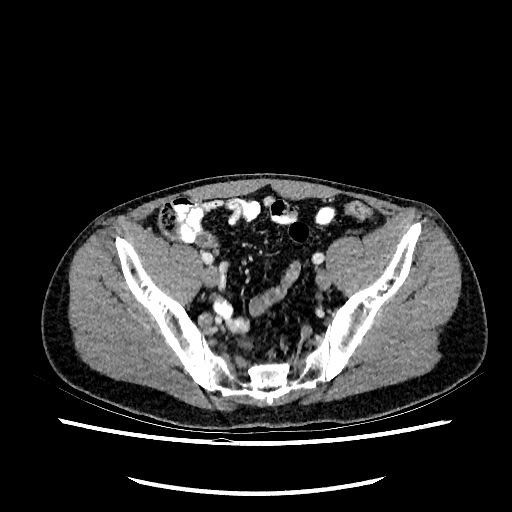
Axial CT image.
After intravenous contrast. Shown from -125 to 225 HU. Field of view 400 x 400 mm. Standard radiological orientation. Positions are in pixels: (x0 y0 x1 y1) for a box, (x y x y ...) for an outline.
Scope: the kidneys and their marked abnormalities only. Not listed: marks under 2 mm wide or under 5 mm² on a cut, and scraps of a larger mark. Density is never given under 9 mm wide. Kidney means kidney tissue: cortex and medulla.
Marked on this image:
No kidney is on this slice, which lies about 12 cm below the level of the kidneys.